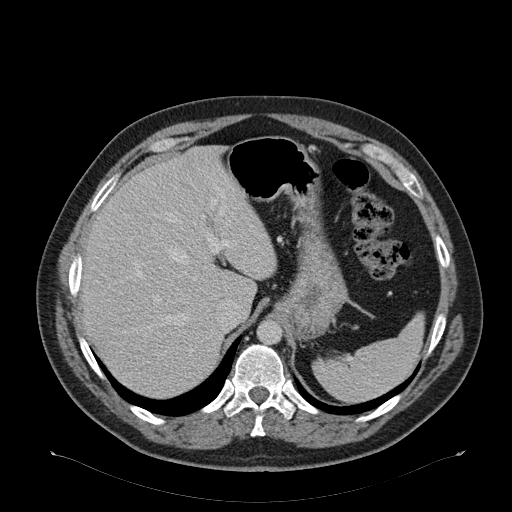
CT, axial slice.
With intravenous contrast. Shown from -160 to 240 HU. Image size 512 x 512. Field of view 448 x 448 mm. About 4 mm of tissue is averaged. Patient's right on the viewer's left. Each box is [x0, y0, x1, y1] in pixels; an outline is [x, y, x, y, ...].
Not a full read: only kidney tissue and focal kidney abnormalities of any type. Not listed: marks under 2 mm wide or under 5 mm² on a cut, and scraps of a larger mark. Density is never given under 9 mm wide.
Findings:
This slice is roughly 3 cm above the level of the kidneys and shows no kidney.